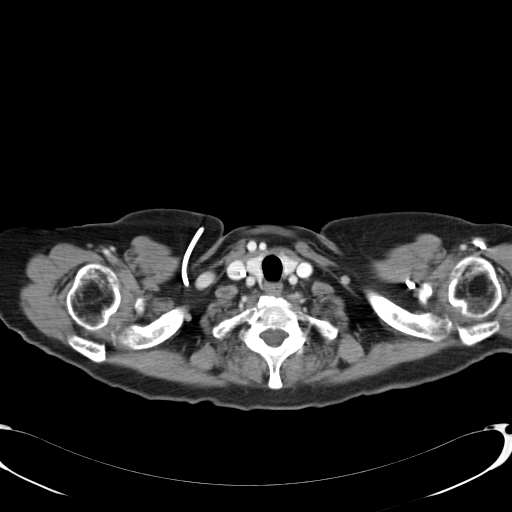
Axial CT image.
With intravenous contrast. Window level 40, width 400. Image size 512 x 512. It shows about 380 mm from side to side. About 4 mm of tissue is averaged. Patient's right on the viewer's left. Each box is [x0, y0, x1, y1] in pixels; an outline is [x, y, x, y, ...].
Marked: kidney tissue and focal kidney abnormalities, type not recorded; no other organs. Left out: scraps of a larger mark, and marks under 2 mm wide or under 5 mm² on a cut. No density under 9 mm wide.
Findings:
No kidney is on this slice, which lies roughly 26 cm above the level of the kidneys.